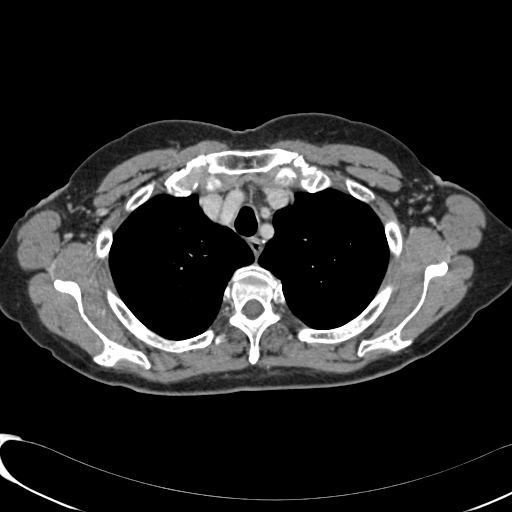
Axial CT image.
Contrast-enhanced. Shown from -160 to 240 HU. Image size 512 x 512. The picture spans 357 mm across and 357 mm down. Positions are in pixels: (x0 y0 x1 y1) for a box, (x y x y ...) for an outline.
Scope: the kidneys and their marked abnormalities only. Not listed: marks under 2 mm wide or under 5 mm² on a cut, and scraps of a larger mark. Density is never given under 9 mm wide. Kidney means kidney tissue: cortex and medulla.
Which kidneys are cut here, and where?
This slice is about 22 cm above the level of the kidneys and shows no kidney.
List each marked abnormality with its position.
None.